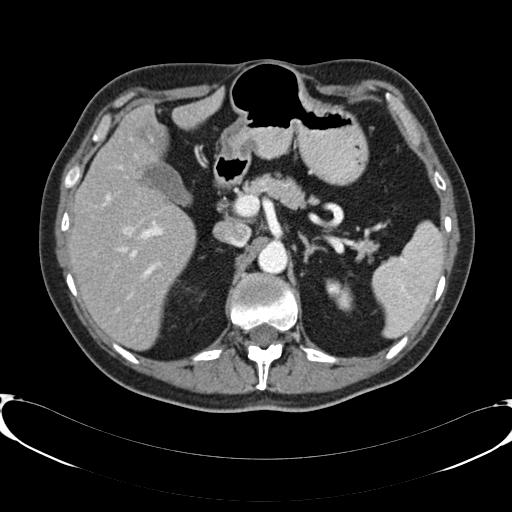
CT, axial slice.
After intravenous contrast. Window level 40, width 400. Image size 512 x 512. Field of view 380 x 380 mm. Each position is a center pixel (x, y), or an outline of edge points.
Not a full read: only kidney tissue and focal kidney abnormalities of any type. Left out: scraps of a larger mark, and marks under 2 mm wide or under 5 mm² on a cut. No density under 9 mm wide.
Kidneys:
This cut lies at the very end of the right kidney. Left kidney tissue: outline (330, 280) (334, 280) (335, 282) (340, 283) (343, 287) (348, 287) (350, 294) (352, 295) (352, 307) (350, 308) (350, 310) (341, 309) (337, 305) (337, 303) (335, 302) (333, 297) (330, 296) (329, 293) (327, 292) (326, 286) (327, 282) (329, 282), at the level of its upper third.
No focal lesion is recorded in the left kidney on this cut.